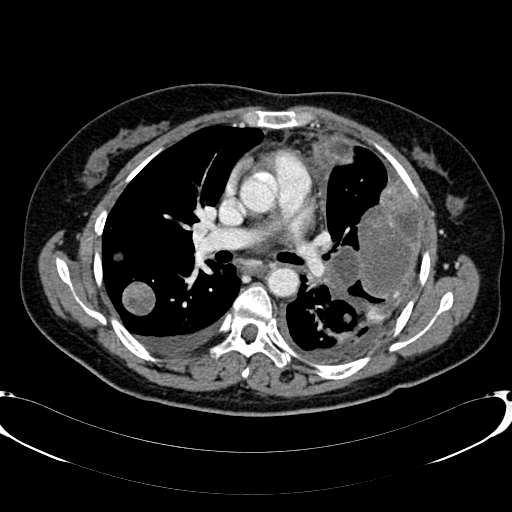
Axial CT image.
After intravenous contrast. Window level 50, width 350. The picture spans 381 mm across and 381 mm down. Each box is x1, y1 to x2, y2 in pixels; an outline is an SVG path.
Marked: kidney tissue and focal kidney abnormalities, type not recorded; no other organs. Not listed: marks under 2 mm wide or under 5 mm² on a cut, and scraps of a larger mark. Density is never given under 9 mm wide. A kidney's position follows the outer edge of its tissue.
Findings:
No kidney is on this slice, which lies roughly 12 cm above the level of the kidneys.